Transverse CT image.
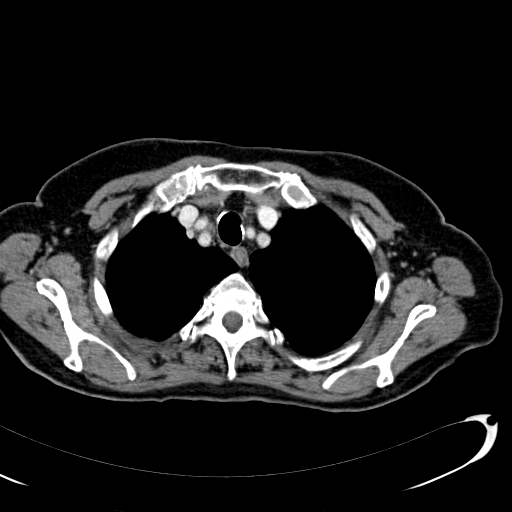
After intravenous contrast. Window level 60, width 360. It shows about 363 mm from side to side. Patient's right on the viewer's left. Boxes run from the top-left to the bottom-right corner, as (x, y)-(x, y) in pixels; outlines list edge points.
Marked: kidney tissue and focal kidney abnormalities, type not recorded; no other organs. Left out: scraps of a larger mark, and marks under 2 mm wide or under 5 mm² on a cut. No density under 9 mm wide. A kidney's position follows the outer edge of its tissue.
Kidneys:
The slice lies above the level of the kidneys, by about 23 cm; no kidney tissue is cut.